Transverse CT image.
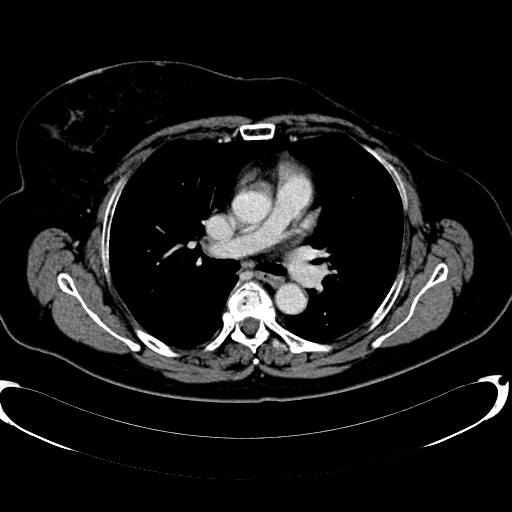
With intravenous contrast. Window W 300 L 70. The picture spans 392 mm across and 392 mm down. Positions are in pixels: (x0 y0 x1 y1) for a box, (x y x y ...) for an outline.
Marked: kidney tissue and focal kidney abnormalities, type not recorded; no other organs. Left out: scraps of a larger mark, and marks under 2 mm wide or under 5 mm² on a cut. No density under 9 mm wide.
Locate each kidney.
No kidney is on this slice, which lies about 14 cm above the level of the kidneys.
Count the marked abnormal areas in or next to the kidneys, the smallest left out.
None.